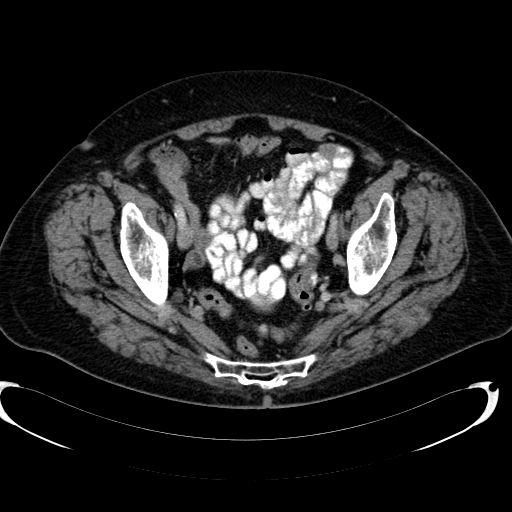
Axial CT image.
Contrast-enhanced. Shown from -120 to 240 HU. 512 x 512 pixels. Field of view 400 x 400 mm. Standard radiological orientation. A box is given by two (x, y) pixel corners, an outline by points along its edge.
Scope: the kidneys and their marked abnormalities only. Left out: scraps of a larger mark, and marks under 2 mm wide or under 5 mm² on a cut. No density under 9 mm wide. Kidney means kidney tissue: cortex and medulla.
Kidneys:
No kidney is on this slice, which lies about 9 cm below the level of the kidneys.